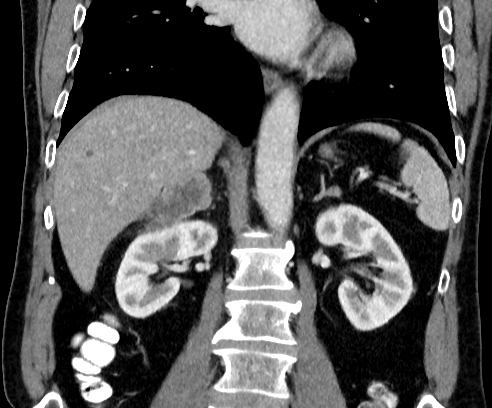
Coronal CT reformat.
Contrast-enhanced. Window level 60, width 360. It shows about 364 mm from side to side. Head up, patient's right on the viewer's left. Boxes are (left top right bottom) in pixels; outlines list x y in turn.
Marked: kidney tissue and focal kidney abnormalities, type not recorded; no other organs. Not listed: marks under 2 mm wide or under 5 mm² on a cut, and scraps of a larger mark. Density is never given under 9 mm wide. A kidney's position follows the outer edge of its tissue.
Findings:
Right kidney tissue: outline (188 221 201 221 209 224 217 232 217 240 214 247 207 254 204 255 187 257 173 262 161 262 155 271 149 276 148 283 152 286 154 286 163 283 169 278 175 278 180 282 180 289 176 296 165 307 149 317 133 318 129 316 124 312 120 306 116 294 116 277 119 271 120 264 127 249 133 241 142 233 178 225). Left kidney tissue: outline (343 204 350 204 361 208 372 215 384 226 403 254 408 264 412 277 413 291 407 304 396 316 387 323 379 328 370 331 361 331 357 329 347 318 339 301 338 288 342 280 348 278 354 281 358 286 359 292 361 294 371 297 377 288 377 280 381 277 381 269 378 267 376 260 370 253 362 253 352 249 347 249 341 245 325 246 319 241 316 233 316 221 319 216 327 210 336 208).
| Finding and side | Description | Size on this cut | Attenuation | Position |
|---|---|---|---|---|
| mass next to the right kidney | probably adrenal | 61 mm | attenuation near 50 HU, lower than the kidney tissue beside it (about 170 HU) | outline (192 175 202 175 208 178 211 185 209 192 211 199 210 205 207 208 193 214 188 218 183 219 178 224 158 229 152 232 145 232 148 227 149 218 144 212 146 211 146 209 151 207 152 201 157 198 165 186 173 180 179 177) |
No focal abnormality is recorded in the left kidney on this cut.